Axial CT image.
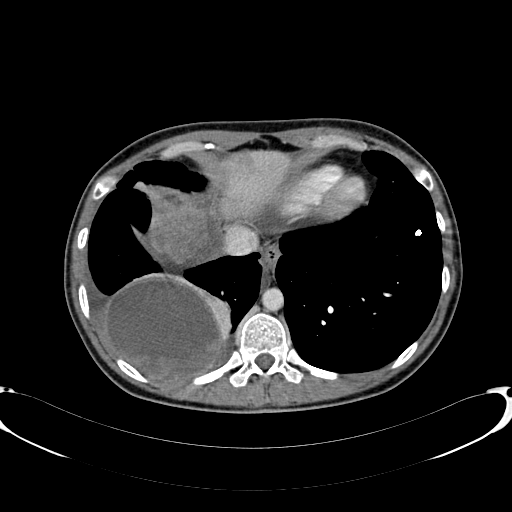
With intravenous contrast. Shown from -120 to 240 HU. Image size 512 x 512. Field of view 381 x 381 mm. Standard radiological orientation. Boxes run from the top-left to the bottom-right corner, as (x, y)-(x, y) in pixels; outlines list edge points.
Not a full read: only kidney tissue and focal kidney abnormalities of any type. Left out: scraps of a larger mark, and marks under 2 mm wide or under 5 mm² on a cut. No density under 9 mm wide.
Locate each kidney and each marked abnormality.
No kidney is on this slice, which lies about 4 cm above the level of the kidneys.